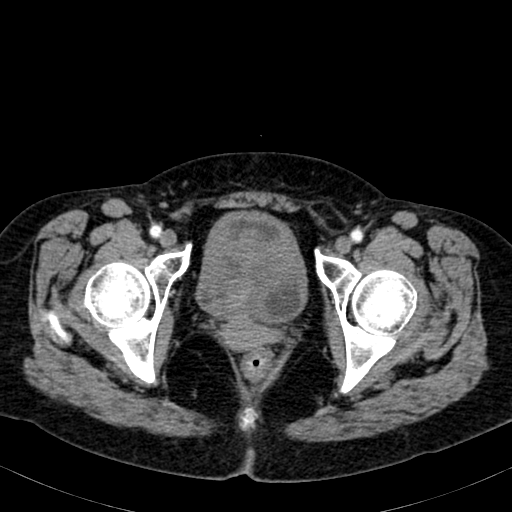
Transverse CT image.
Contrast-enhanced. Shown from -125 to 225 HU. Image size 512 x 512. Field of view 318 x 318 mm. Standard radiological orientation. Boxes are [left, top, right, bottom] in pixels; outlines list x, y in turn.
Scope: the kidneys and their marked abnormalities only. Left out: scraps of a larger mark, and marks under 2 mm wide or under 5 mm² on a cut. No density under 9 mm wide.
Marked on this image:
This slice is roughly 19 cm below the level of the kidneys and shows no kidney.